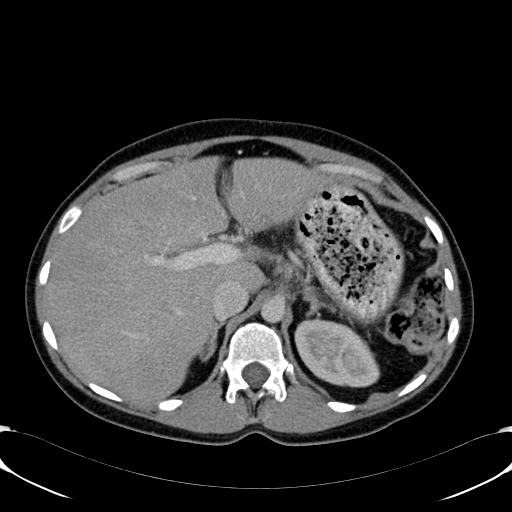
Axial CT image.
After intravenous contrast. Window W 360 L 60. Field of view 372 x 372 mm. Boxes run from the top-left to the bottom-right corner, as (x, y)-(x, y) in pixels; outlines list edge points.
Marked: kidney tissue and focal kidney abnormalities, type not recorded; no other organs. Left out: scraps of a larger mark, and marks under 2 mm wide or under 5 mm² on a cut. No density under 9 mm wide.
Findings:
The right kidney is not seen on this cut. Left kidney (293, 319)-(381, 389), cut through its upper third.
The left kidney shows no marked lesion here.